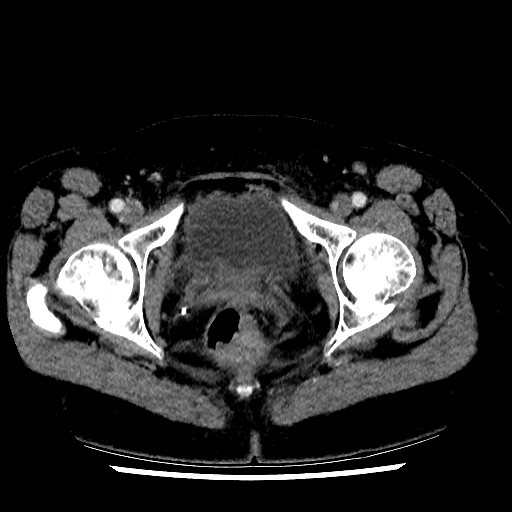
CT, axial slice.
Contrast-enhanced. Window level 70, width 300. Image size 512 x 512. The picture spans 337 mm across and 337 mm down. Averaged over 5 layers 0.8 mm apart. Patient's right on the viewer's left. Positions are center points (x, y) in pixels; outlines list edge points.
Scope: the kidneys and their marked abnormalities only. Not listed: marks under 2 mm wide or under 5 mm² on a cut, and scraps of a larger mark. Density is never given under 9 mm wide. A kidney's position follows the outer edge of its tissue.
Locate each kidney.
This slice is about 18 cm below the level of the kidneys and shows no kidney.
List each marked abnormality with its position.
None.